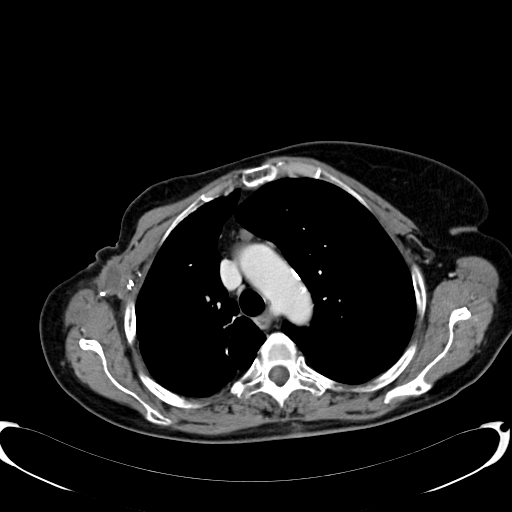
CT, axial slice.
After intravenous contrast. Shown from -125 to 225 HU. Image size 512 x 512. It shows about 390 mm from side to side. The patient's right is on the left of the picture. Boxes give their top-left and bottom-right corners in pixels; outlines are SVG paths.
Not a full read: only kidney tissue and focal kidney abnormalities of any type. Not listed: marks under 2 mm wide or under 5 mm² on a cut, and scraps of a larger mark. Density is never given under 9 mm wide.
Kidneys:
This slice is roughly 21 cm above the level of the kidney and shows no kidney.